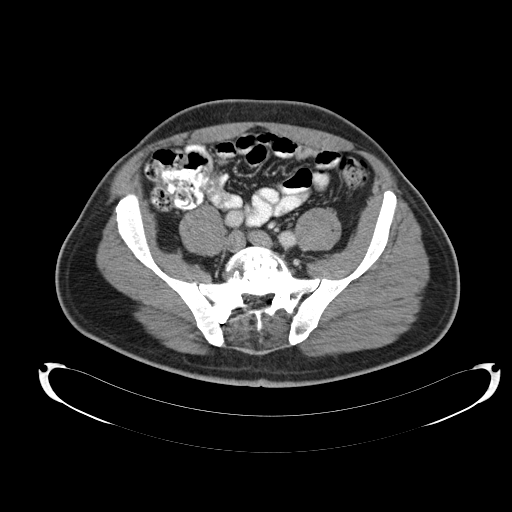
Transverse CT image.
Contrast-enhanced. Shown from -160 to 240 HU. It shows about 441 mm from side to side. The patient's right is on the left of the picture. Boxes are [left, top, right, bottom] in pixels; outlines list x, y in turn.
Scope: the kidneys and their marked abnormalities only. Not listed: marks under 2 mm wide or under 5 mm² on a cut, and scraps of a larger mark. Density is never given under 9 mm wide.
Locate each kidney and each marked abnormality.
This slice is roughly 7 cm below the level of the kidneys and shows no kidney.